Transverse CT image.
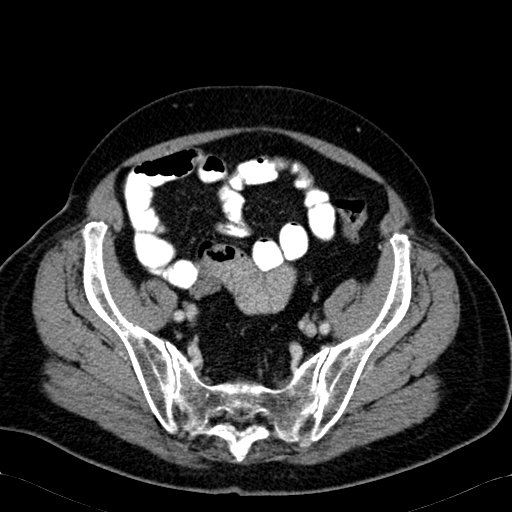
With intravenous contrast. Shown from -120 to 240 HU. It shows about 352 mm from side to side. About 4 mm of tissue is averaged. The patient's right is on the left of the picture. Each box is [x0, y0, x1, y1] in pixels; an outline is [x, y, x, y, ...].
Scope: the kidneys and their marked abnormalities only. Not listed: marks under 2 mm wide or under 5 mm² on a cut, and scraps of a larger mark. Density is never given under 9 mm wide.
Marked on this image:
No kidney is on this slice, which lies roughly 9 cm below the level of the kidney.